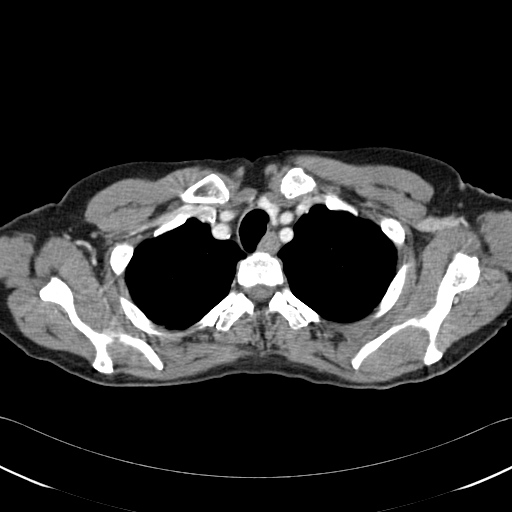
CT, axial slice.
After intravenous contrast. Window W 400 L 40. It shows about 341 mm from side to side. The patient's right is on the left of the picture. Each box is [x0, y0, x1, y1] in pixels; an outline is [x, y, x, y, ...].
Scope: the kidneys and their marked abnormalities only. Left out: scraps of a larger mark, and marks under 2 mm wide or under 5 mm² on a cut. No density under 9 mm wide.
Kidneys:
This slice is about 21 cm above the level of the kidneys and shows no kidney.